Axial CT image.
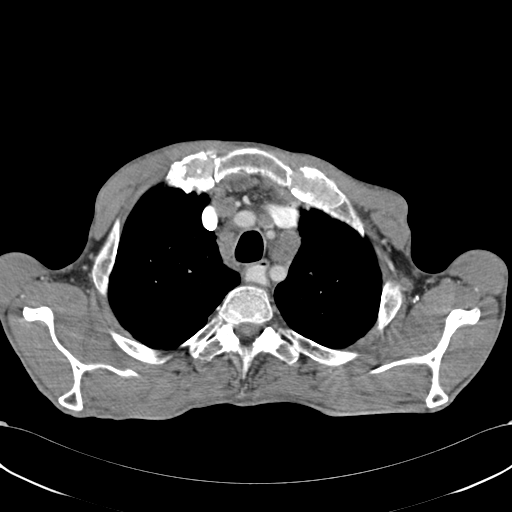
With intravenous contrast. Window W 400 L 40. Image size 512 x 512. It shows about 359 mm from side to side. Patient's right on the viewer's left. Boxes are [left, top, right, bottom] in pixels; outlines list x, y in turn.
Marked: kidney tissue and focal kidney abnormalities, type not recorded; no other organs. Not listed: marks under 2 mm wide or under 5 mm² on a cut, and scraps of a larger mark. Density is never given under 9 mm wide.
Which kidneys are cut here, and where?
The slice lies above the level of the kidney, by about 27 cm; no kidney tissue is cut.
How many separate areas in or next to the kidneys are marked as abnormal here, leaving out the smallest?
None.